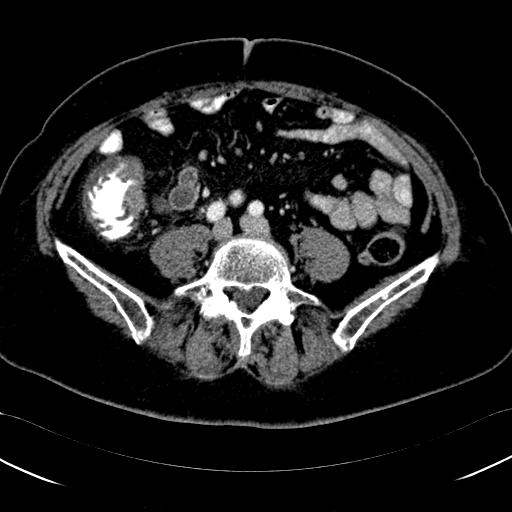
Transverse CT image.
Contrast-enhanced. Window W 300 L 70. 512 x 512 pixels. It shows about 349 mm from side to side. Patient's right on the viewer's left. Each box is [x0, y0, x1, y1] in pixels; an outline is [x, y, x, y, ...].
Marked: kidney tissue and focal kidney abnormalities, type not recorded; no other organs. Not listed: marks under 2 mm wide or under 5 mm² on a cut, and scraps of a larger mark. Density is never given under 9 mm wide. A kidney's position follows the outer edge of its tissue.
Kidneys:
This slice is roughly 3 cm below the level of the kidneys and shows no kidney.